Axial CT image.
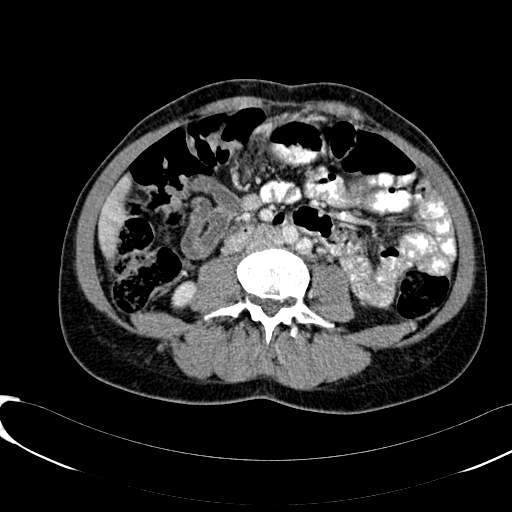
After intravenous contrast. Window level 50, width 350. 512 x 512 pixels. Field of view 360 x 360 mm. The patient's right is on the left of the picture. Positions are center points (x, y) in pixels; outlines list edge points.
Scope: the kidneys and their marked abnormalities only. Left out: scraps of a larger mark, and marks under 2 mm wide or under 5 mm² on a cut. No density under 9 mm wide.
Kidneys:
Right kidney tissue: outline (185, 282) (193, 282) (196, 284) (195, 298) (185, 307) (175, 307) (174, 306) (175, 290) (182, 283), at the level of its lower third. The left kidney ends at about this level.
The right kidney shows no marked lesion here.